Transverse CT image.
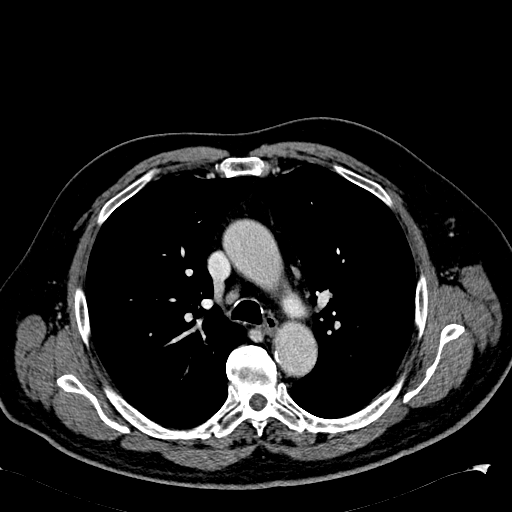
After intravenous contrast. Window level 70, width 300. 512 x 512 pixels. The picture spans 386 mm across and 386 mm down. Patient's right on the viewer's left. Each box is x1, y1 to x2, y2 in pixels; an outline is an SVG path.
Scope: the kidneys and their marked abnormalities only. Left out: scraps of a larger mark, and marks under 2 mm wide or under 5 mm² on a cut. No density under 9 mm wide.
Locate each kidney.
No kidney is on this slice, which lies roughly 21 cm above the level of the kidney.
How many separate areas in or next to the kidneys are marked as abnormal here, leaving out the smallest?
None.